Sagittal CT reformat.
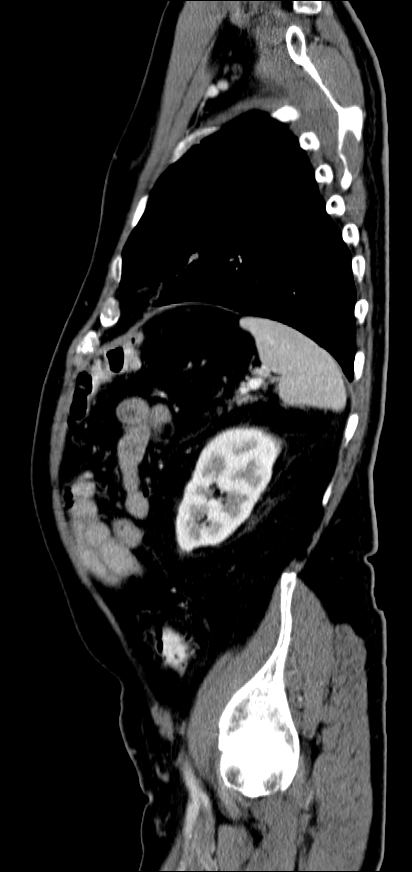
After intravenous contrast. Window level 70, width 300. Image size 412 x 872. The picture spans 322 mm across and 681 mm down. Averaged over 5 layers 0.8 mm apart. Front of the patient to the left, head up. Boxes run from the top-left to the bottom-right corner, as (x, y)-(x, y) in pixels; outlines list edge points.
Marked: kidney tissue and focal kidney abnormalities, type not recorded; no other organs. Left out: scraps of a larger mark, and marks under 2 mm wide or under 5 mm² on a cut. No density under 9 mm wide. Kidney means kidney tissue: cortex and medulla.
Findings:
Left kidney (174, 426)-(283, 556).
The left kidney shows no marked focal lesion here.